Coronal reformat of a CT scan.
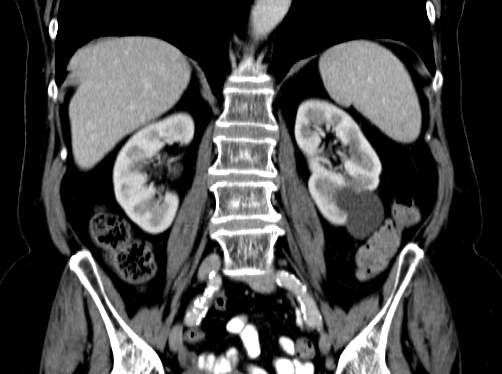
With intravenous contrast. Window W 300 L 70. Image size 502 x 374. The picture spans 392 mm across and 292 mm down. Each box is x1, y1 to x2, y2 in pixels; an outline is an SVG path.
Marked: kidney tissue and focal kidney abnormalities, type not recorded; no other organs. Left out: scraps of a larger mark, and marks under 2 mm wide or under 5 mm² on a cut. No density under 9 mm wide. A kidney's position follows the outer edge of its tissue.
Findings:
The right renal parenchyma is at x1=112 y1=111 x2=196 y2=236. Left kidney tissue: outline M308 100L325 101L348 113L356 121L363 135L366 137L379 156L380 162L382 164V171L380 173L379 182L376 189L377 192L372 190H364L362 188L348 186L338 187L335 189V203L339 210L342 213L346 214V224L335 225L329 221L320 212L308 187L311 174L308 162V157H310L307 156L300 149L294 135L298 109L301 104Z.
4.6 x 3.5 cm focal abnormality of the left kidney, lateral lower pole, outline M343 186H354L363 188L365 190H374L384 208V218L382 222L368 238L364 240H355L349 234V231L346 226V215L341 213L335 204V188Z; about 10 HU inside, close to water in density.